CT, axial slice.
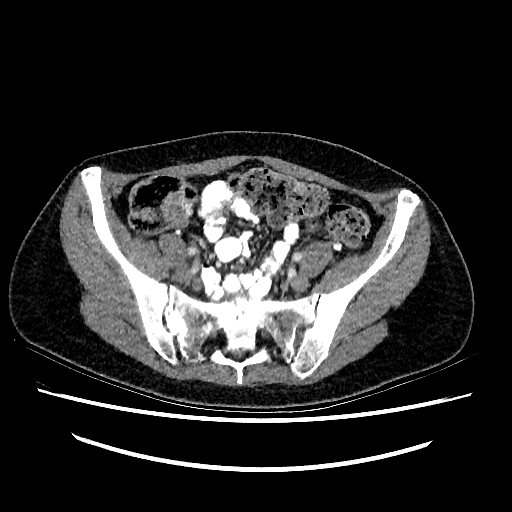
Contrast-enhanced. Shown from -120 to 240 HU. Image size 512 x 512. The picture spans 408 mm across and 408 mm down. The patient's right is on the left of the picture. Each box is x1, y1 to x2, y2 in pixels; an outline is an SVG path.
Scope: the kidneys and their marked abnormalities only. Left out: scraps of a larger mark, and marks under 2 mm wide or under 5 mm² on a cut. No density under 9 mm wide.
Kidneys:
No kidney is on this slice, which lies about 9 cm below the level of the kidneys.